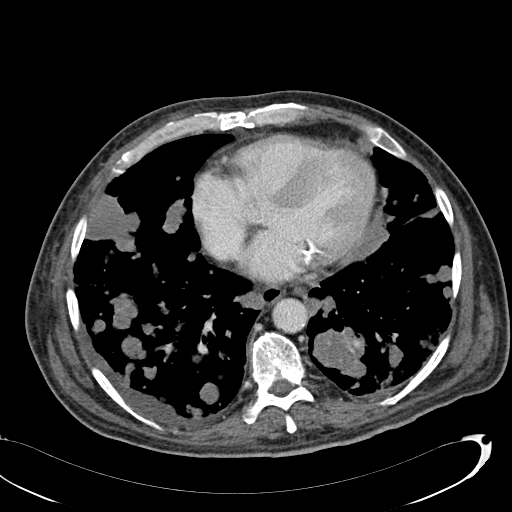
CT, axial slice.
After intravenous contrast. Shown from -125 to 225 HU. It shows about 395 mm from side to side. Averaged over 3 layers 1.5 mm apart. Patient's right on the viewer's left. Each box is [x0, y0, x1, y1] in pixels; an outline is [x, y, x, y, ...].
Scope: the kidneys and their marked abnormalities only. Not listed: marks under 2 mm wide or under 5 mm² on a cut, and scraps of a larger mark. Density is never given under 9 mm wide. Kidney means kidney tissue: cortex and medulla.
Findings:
No kidney is on this slice, which lies roughly 7 cm above the level of the kidneys.